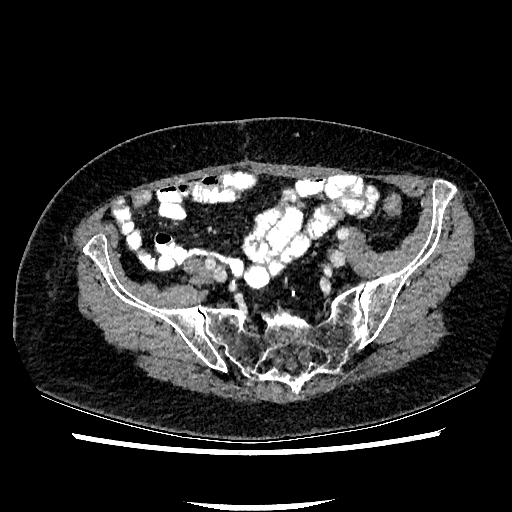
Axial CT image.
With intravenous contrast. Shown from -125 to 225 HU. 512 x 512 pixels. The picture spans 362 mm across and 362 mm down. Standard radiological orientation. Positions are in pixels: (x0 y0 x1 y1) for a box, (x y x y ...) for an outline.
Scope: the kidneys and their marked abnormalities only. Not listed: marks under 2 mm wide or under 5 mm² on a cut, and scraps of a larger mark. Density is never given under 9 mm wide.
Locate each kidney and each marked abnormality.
No kidney is on this slice, which lies about 7 cm below the level of the kidneys.